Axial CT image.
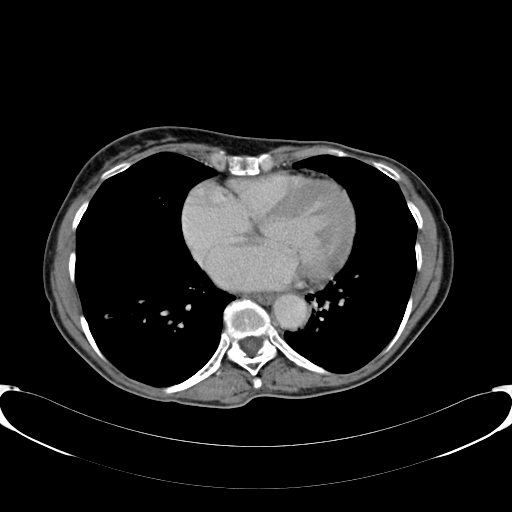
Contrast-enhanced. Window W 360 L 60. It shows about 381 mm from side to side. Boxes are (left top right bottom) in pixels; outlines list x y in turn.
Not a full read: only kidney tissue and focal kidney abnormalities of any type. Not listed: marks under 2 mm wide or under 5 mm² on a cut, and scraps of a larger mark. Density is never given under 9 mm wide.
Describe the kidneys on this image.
The slice lies above the level of the kidneys, by about 8 cm; no kidney tissue is cut.